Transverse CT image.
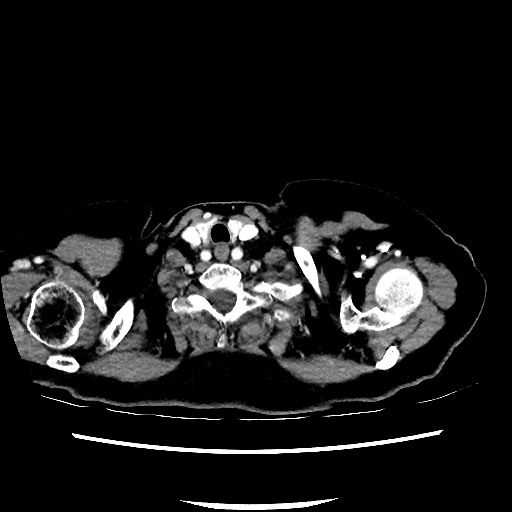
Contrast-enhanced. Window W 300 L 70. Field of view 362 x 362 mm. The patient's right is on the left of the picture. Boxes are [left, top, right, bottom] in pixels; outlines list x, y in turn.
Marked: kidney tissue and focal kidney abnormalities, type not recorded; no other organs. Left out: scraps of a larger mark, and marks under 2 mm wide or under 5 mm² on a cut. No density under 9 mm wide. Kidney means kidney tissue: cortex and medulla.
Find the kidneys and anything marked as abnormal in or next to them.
The slice lies above the level of the kidneys, by about 27 cm; no kidney tissue is cut.